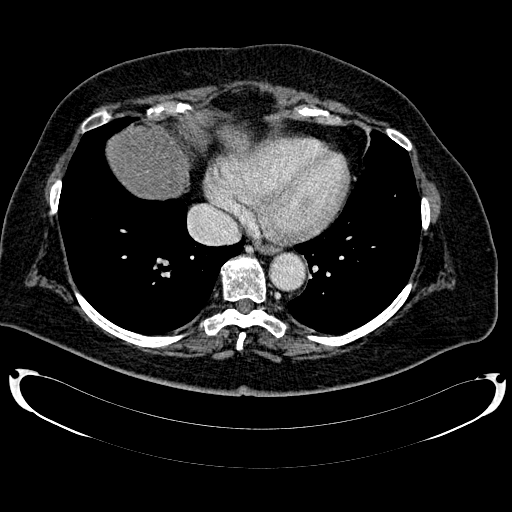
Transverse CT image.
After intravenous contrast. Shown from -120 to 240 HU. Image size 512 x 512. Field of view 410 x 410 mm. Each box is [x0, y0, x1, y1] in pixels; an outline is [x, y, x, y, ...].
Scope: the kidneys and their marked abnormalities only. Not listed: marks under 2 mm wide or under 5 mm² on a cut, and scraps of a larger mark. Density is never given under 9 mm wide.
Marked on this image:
This slice is roughly 12 cm above the level of the kidney and shows no kidney.